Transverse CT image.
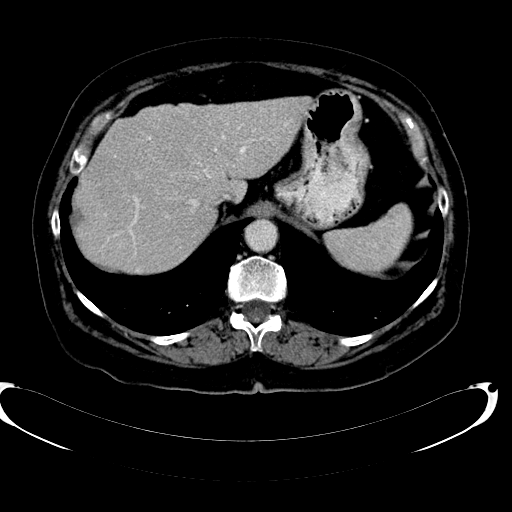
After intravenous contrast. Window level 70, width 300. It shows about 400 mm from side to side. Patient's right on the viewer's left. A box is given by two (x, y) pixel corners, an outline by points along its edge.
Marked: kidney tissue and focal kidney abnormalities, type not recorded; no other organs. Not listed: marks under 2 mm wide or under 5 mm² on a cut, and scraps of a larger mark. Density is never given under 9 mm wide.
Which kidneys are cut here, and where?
This slice is roughly 3 cm above the level of the kidneys and shows no kidney.
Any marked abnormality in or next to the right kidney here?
No.
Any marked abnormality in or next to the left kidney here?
No.